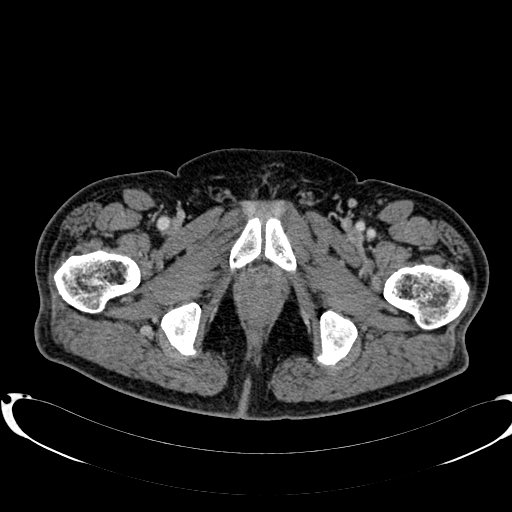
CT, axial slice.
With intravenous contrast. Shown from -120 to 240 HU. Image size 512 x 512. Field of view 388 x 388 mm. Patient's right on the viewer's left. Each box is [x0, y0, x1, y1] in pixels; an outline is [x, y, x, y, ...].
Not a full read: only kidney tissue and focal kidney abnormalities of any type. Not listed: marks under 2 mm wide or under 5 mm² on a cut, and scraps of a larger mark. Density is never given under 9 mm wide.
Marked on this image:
The slice lies below the level of the kidneys, by about 19 cm; no kidney tissue is cut.